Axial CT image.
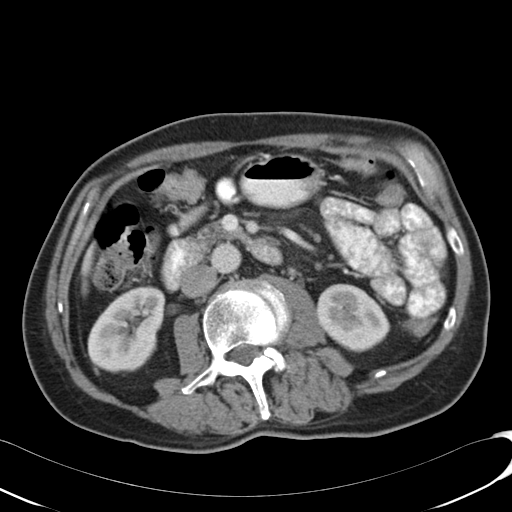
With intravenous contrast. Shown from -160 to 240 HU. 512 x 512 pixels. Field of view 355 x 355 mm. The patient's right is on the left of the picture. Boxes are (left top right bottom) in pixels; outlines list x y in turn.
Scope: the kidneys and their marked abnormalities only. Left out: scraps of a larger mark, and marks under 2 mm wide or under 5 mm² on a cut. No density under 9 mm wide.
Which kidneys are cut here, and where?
Right kidney tissue: (86 286 166 372). Left kidney (316 282 390 353), cut through its lower third.
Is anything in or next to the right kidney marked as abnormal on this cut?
No. The right kidney shows no marked focal abnormality here.
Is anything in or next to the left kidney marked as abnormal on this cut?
No. No focal abnormality is marked in the left kidney on this image.